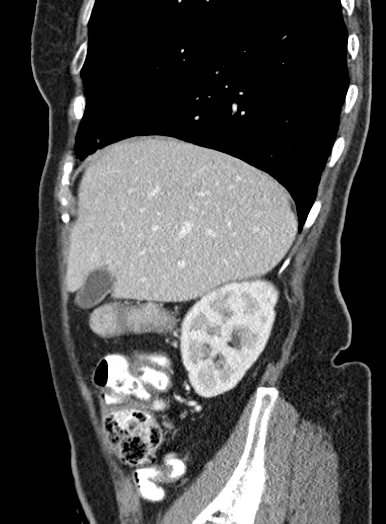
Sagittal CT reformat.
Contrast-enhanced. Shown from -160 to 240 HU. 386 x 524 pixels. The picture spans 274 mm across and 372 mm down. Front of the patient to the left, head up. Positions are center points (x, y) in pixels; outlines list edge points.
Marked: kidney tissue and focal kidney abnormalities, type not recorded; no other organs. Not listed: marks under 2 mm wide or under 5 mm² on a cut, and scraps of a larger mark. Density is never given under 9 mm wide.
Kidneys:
Right kidney tissue: outline (256, 280) (271, 283) (276, 289) (278, 295) (275, 307) (275, 316) (271, 328) (271, 334) (265, 344) (265, 348) (259, 354) (257, 360) (245, 373) (234, 388) (215, 397) (202, 397) (194, 390) (189, 380) (189, 374) (183, 363) (181, 346) (183, 322) (193, 305) (207, 293) (226, 284) (252, 282).
No focal abnormality is marked in the right kidney on this image.